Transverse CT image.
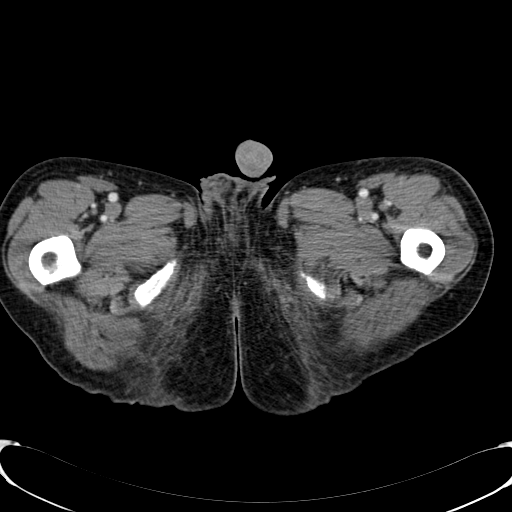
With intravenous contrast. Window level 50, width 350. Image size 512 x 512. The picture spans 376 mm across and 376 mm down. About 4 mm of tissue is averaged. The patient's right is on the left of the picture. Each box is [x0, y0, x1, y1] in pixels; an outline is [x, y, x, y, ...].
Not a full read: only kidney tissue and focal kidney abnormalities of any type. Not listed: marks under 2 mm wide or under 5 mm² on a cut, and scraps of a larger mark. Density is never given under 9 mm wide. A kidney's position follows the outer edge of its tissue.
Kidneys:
This slice is roughly 24 cm below the level of the kidneys and shows no kidney.